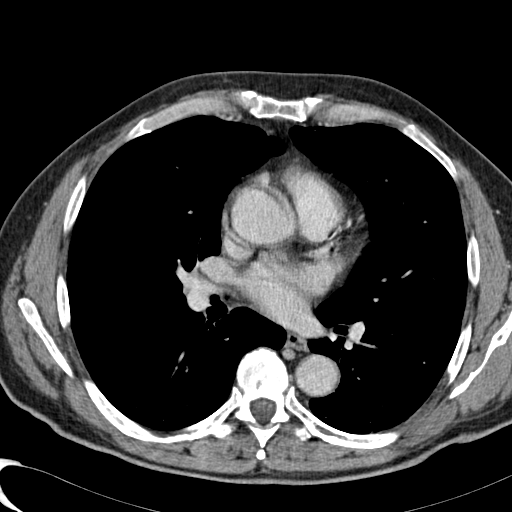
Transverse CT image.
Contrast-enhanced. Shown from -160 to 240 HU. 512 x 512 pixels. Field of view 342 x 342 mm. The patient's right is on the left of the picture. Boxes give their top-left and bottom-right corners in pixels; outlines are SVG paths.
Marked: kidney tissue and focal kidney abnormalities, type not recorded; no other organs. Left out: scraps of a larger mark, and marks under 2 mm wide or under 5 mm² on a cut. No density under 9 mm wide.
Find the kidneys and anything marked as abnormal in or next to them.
No kidney is on this slice, which lies roughly 13 cm above the level of the kidneys.